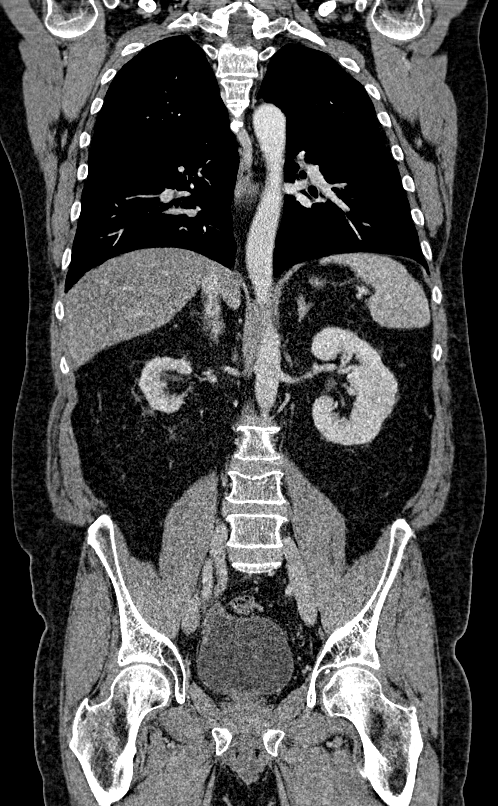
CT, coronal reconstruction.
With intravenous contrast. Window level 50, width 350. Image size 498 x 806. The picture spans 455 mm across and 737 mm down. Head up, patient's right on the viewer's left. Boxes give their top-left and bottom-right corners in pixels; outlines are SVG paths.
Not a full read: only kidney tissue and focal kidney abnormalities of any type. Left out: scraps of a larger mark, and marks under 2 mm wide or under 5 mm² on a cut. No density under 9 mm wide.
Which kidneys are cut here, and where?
Right kidney tissue: x1=137 y1=355 x2=194 y2=415. The left renal parenchyma is at x1=309 y1=325 x2=400 y2=447.
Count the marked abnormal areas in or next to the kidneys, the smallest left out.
None.
No focal abnormality is marked in either kidney on this image.